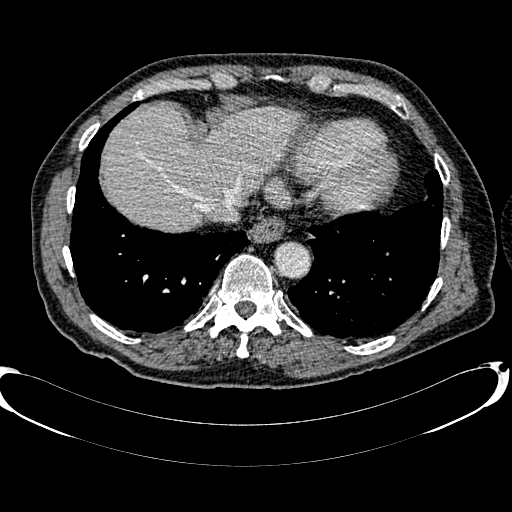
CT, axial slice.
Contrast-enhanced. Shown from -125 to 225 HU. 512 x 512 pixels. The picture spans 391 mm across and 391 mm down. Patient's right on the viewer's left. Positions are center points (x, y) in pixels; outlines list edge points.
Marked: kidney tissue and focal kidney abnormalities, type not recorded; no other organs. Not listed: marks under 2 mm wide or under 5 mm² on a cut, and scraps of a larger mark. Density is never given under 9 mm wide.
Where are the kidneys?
No kidney is on this slice, which lies about 6 cm above the level of the kidneys.
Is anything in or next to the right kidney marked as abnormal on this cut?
No.
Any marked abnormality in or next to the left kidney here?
No.